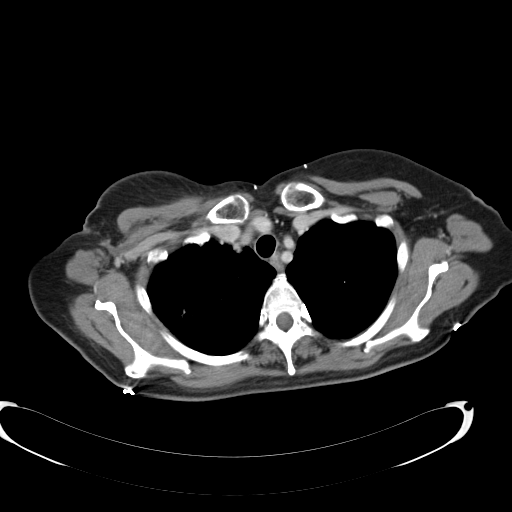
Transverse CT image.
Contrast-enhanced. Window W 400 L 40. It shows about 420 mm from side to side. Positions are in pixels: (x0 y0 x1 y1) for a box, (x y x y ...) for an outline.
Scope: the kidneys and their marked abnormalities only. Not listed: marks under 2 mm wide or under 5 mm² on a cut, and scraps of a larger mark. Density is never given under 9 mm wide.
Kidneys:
This slice is about 22 cm above the level of the kidneys and shows no kidney.